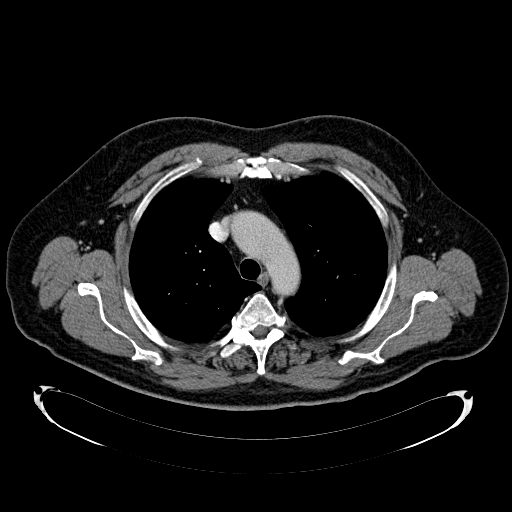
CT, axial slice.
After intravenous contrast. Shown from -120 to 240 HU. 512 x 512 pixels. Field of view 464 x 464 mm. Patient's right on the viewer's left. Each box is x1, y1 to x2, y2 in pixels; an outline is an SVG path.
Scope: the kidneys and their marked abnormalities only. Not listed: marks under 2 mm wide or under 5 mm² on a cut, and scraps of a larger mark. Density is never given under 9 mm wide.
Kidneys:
The slice lies above the level of the kidneys, by about 22 cm; no kidney tissue is cut.